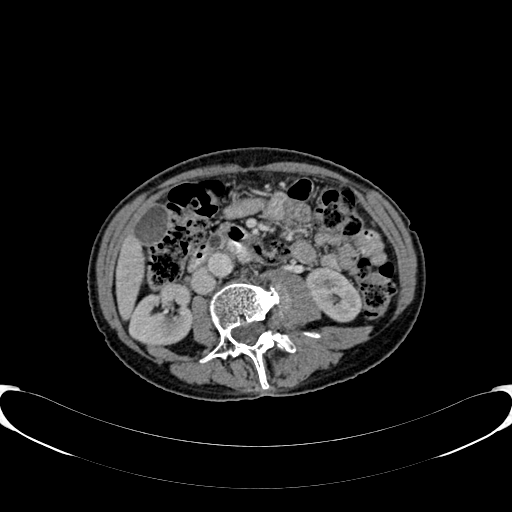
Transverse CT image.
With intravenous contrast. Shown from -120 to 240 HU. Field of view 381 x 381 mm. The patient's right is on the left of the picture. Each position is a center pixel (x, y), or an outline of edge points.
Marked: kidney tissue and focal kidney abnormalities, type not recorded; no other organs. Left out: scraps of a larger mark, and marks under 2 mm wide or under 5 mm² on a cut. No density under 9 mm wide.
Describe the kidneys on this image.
Right kidney tissue: outline (170, 284) (183, 285) (187, 287) (191, 295) (191, 301) (188, 304) (188, 307) (191, 313) (193, 314) (193, 324) (188, 334) (184, 339) (178, 342) (160, 347) (150, 346) (135, 340) (129, 333) (129, 325) (135, 308) (148, 295) (159, 295) (161, 290) (165, 286). Left kidney tissue: outline (318, 268) (328, 268) (340, 273) (348, 280) (357, 291) (361, 298) (361, 310) (353, 320) (349, 322) (338, 322) (329, 318) (322, 310) (320, 310) (313, 299) (306, 283) (306, 277) (308, 273), at the level of its lower pole.
No abnormality is recorded in either kidney on this cut.